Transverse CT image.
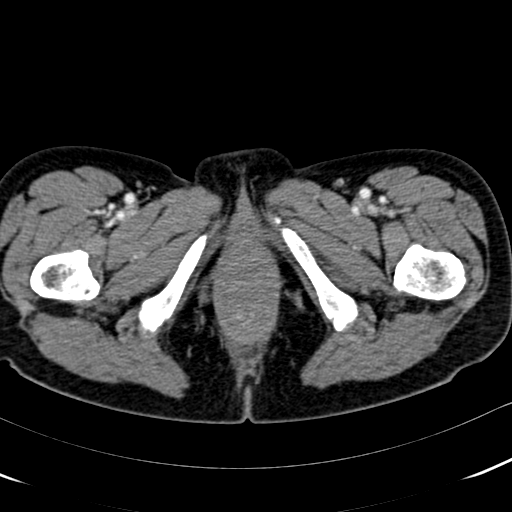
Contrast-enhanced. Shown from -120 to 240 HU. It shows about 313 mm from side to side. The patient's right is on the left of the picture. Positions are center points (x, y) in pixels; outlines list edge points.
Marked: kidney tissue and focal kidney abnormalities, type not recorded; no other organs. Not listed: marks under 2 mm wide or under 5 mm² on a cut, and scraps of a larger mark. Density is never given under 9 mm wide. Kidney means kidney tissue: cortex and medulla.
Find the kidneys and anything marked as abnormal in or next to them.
This slice is roughly 22 cm below the level of the kidneys and shows no kidney.